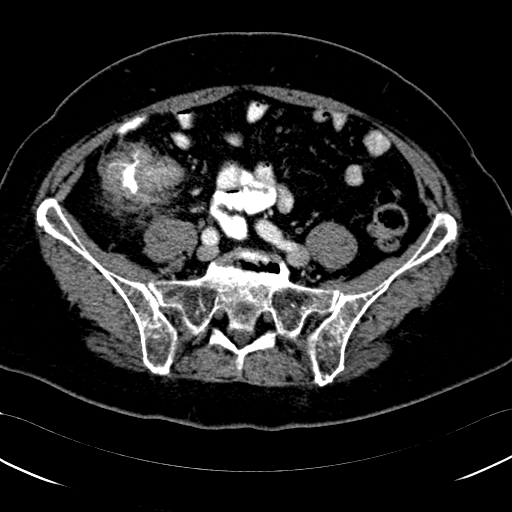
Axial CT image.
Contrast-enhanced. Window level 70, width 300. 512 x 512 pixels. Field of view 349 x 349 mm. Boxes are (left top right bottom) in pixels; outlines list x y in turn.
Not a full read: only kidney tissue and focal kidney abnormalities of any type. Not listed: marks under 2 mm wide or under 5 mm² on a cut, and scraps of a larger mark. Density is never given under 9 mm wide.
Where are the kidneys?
The slice lies below the level of the kidneys, by roughly 6 cm; no kidney tissue is cut.
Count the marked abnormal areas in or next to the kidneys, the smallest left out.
None.